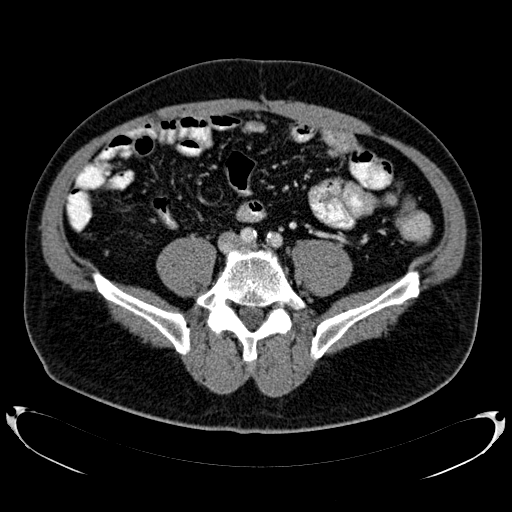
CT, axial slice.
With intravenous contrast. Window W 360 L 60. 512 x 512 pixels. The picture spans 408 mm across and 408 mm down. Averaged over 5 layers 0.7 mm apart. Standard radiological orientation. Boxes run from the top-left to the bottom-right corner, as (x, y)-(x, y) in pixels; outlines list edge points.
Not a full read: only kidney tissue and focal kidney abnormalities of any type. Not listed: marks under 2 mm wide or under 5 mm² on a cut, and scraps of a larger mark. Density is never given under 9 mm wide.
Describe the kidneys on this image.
This slice is less than 3 cm below the level of the kidneys and shows no kidney.